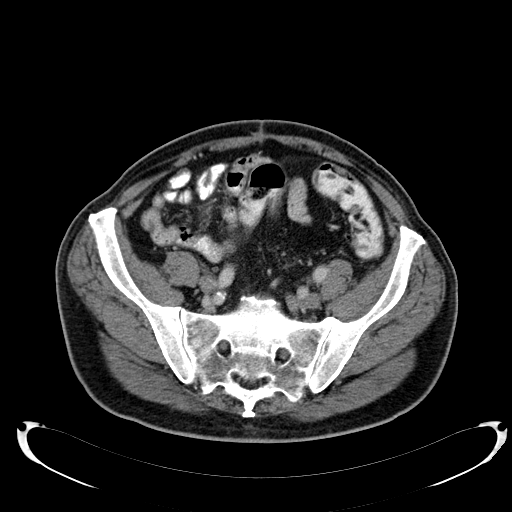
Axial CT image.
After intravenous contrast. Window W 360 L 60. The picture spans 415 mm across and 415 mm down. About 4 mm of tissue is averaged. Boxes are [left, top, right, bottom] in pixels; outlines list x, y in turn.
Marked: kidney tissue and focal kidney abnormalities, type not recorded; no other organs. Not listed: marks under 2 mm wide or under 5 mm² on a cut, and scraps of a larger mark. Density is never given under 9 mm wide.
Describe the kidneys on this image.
No kidney is on this slice, which lies roughly 7 cm below the level of the kidneys.